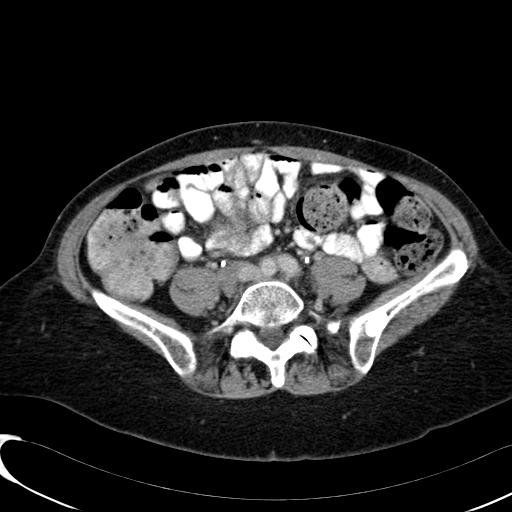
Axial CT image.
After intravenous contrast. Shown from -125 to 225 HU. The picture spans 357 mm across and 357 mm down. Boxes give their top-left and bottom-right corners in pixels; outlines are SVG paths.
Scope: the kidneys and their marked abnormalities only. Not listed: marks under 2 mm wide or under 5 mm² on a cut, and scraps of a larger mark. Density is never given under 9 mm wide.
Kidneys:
No kidney is on this slice, which lies roughly 4 cm below the level of the kidneys.